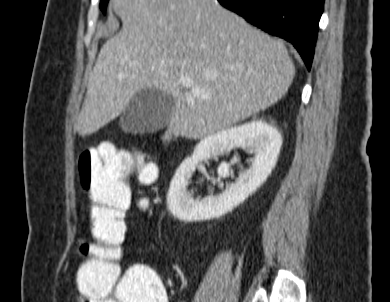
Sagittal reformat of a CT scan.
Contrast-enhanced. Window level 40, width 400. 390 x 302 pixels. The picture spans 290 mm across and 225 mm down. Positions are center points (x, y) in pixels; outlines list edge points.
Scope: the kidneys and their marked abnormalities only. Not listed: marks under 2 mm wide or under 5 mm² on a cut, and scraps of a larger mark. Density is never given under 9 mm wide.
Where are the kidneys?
Right kidney tissue: outline (257, 119) (261, 119) (273, 125) (282, 136) (282, 145) (277, 155) (277, 161) (273, 167) (272, 173) (268, 176) (266, 181) (263, 182) (262, 185) (244, 202) (220, 218) (217, 218) (215, 220) (199, 220) (197, 222) (183, 222) (179, 220) (170, 212) (167, 204) (168, 190) (170, 188) (172, 178) (175, 176) (178, 167) (187, 157) (190, 157) (193, 154) (198, 143) (212, 133) (217, 133) (223, 129) (231, 129) (232, 127) (235, 127) (237, 125) (242, 125) (248, 121) (255, 121).
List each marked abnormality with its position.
None to list on this cut.